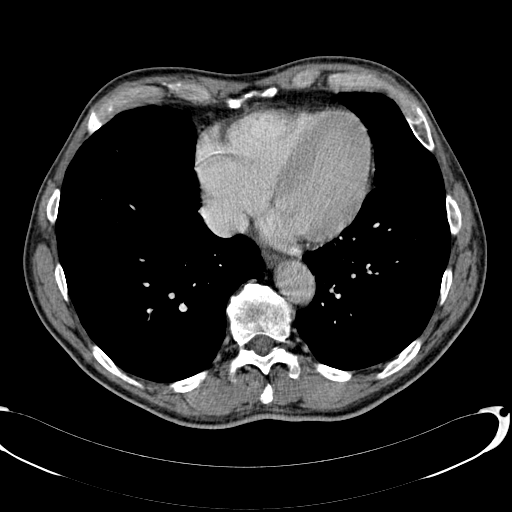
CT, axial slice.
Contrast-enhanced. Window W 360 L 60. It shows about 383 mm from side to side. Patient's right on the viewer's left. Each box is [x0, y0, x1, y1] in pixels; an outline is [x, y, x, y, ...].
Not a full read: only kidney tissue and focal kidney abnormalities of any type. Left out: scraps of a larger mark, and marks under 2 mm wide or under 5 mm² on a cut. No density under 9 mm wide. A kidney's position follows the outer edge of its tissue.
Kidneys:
This slice is about 8 cm above the level of the kidneys and shows no kidney.